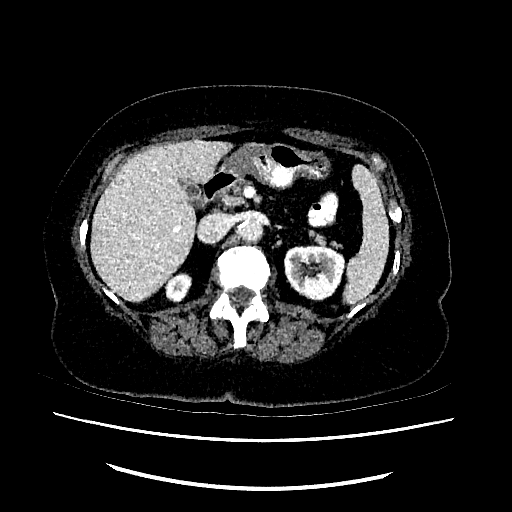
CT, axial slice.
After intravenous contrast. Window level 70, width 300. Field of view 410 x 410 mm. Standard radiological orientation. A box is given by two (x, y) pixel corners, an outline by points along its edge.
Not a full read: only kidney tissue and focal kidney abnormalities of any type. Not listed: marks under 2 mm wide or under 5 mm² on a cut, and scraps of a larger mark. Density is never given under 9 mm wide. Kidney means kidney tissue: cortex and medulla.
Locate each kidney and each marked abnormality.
The right renal parenchyma is at (164, 272)-(193, 304), at the level of its upper pole. Left kidney tissue: (282, 244)-(346, 302), cut through its upper pole.
No focal abnormality is marked in the left kidney on this image.